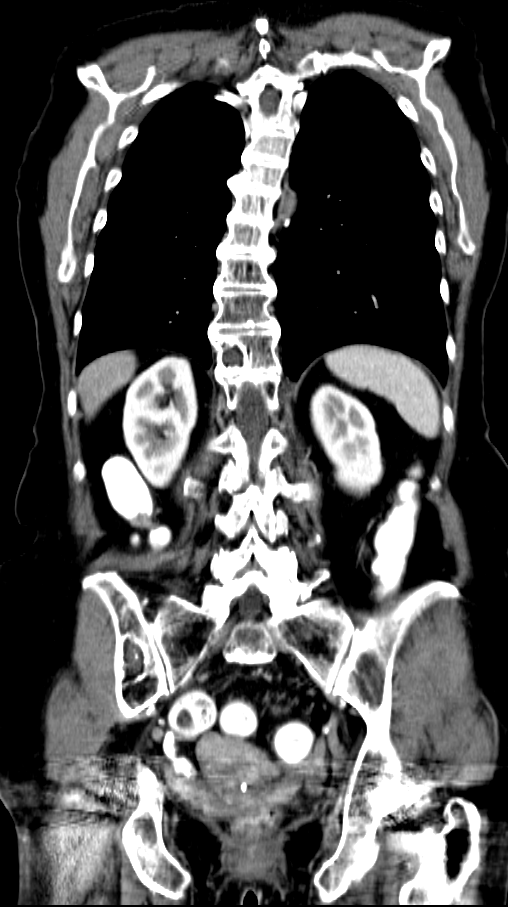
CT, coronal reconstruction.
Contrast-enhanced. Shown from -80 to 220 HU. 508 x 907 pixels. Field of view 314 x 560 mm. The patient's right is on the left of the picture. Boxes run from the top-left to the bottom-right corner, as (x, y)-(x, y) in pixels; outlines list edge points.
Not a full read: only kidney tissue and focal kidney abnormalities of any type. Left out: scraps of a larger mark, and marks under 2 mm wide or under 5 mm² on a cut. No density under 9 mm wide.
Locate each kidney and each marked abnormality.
The right renal parenchyma is at (120, 352)-(199, 488). Left kidney (310, 384)-(385, 495).
No focal abnormality is marked in the left kidney on this image.